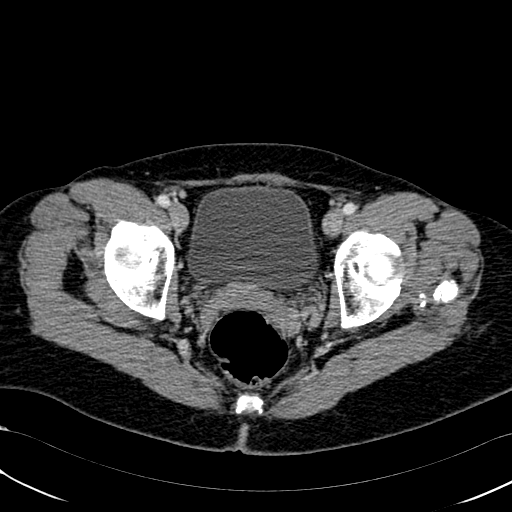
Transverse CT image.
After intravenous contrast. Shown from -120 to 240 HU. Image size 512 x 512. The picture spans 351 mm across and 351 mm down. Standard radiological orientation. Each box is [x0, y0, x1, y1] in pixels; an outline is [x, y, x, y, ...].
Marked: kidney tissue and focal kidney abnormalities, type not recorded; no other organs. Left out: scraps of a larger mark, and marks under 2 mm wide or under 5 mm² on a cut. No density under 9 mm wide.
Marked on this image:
This slice is about 16 cm below the level of the kidneys and shows no kidney.